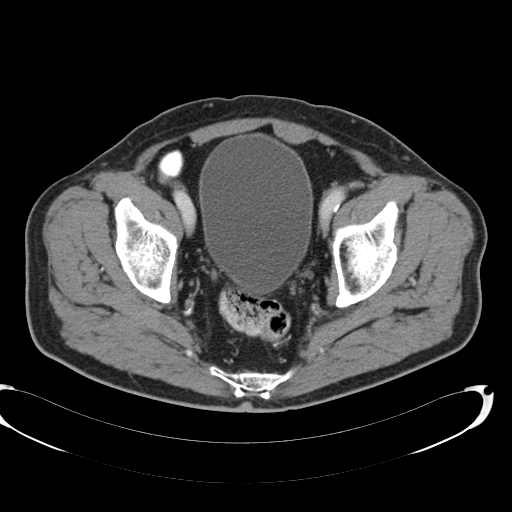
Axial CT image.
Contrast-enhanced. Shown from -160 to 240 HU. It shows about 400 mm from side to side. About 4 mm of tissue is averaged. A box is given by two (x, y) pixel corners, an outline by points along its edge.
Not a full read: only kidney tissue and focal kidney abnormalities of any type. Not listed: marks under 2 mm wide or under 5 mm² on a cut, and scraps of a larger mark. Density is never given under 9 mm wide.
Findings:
The slice lies below the level of the kidney, by about 13 cm; no kidney tissue is cut.